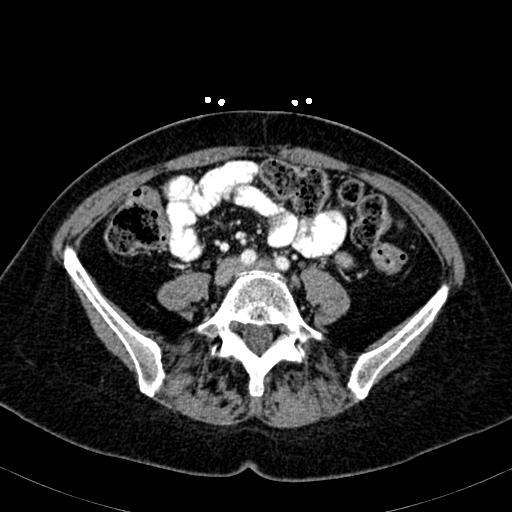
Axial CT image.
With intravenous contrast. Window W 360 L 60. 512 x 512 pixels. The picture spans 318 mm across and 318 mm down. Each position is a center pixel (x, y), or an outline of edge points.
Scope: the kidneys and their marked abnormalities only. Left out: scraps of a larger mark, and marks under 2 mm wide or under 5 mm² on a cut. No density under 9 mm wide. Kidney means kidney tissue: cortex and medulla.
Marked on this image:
This slice is roughly 6 cm below the level of the kidneys and shows no kidney.